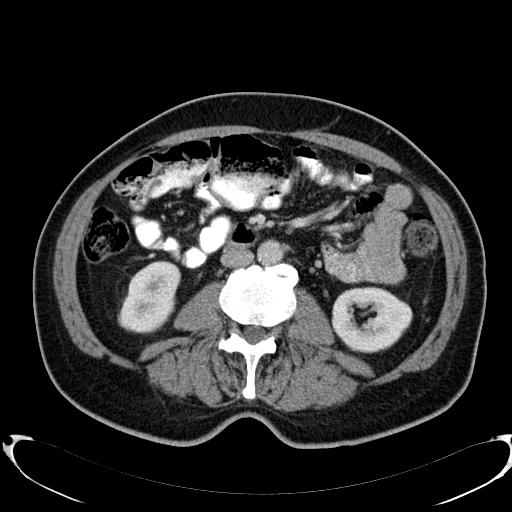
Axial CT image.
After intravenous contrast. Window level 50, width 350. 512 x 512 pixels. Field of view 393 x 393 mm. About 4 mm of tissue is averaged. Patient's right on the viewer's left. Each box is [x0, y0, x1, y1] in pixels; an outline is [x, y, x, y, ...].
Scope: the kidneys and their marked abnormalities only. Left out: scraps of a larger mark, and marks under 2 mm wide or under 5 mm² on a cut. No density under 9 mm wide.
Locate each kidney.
The right renal parenchyma is at [118, 259, 183, 334], cut through its lower third. Left kidney [330, 285, 414, 354].
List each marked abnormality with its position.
No focal abnormality is marked in either kidney on this image.